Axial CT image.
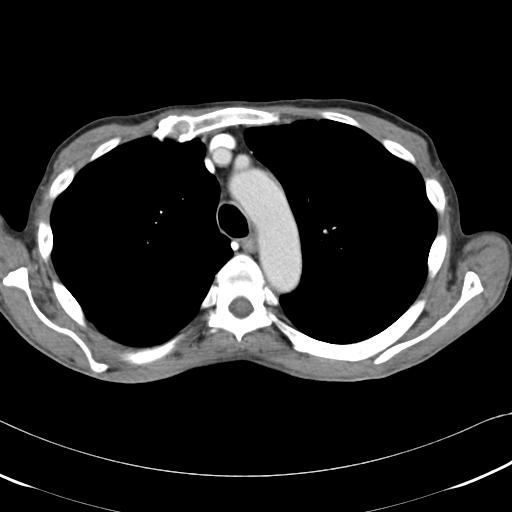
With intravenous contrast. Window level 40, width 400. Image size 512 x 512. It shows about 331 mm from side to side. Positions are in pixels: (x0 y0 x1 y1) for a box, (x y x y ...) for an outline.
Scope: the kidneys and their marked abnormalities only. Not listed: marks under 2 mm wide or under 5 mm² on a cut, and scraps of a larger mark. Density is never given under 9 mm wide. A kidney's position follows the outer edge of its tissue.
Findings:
No kidney is on this slice, which lies roughly 17 cm above the level of the kidneys.